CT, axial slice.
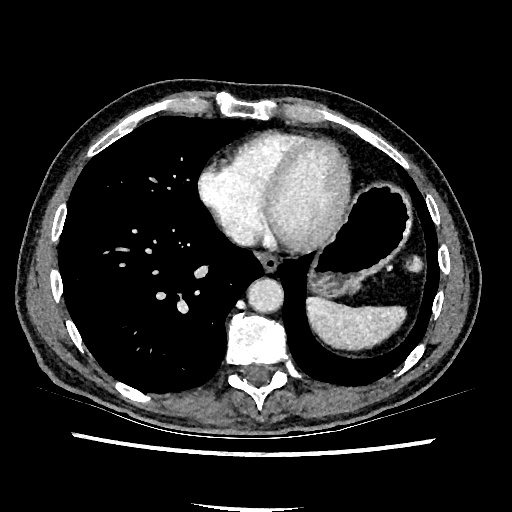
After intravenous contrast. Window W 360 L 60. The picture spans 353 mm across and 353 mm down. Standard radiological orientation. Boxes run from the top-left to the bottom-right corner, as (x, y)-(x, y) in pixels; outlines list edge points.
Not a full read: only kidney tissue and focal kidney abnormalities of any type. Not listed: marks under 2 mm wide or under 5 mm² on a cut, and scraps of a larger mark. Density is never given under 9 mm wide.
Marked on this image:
The slice lies above the level of the kidneys, by roughly 5 cm; no kidney tissue is cut.